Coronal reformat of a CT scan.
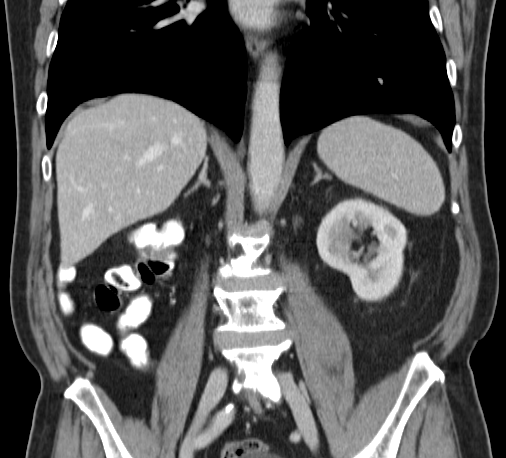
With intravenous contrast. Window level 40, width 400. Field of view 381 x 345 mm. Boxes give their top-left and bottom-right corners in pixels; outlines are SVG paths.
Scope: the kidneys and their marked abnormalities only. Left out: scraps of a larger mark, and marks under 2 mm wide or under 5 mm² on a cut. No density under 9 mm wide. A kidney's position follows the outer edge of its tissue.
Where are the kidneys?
The right kidney is not seen on this cut. Left kidney tissue: outline M355 198L371 201L387 209L404 225L407 231V244L403 253V273L400 281L396 288L387 297L378 301H366L357 296L352 287V283L348 275L346 273L333 269L327 265L320 256L317 247V234L323 218L339 202Z.
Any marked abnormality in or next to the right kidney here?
No.
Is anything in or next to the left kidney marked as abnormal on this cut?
None to list on this cut.